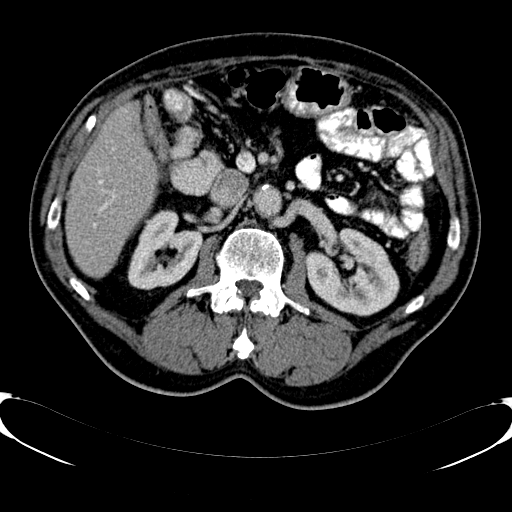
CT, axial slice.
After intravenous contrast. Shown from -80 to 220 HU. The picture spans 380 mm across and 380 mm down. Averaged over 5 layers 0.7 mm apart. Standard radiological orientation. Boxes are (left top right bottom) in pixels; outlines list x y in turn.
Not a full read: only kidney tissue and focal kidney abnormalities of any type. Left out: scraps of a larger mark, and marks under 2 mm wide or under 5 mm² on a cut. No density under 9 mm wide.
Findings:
Right kidney tissue: (126 209 205 291). Left kidney (305 227 401 317); the slice crosses its interpolar region.
No abnormality is recorded in either kidney on this cut.